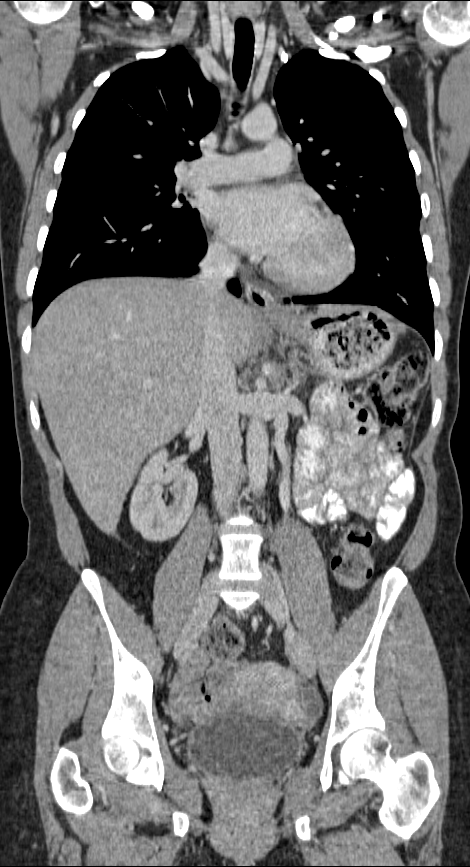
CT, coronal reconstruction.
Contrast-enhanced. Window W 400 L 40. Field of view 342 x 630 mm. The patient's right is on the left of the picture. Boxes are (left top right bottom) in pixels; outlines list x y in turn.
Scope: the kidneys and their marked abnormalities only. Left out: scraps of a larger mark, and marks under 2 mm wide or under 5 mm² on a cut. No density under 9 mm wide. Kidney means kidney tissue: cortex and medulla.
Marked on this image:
Right kidney tissue: outline (159 450 166 450 167 452 168 464 165 466 164 469 171 473 171 485 167 485 163 488 162 497 164 499 174 498 173 496 176 474 181 468 192 471 197 476 197 500 195 502 188 523 177 537 169 541 165 541 163 543 158 541 146 541 136 533 131 523 129 513 129 505 131 502 131 497 135 485 143 473 145 464). No left kidney on this image.
The right kidney shows no marked focal abnormality here.